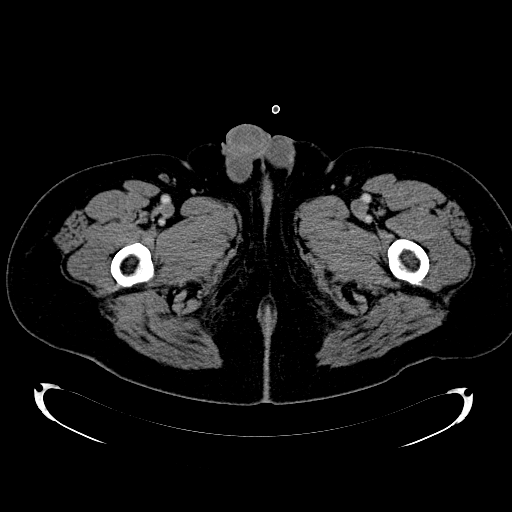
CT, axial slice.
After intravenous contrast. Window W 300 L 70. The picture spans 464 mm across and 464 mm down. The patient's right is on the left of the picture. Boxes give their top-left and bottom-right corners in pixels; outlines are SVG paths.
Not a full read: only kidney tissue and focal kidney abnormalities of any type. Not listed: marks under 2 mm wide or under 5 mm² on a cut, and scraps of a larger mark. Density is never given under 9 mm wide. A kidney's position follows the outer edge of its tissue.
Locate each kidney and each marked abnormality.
The slice lies below the level of the kidneys, by about 27 cm; no kidney tissue is cut.